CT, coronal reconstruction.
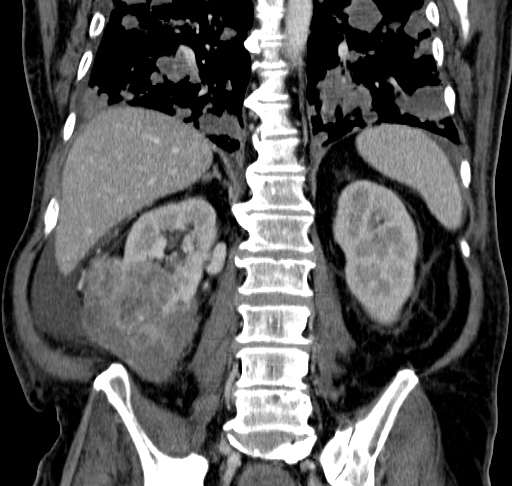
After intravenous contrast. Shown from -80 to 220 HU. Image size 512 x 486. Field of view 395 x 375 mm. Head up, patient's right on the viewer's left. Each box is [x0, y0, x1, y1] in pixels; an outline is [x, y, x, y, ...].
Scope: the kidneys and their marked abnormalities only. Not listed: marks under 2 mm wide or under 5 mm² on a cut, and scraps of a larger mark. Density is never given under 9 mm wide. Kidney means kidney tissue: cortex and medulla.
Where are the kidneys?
Right kidney tissue: outline [189, 198, 203, 198, 213, 207, 213, 209, 215, 210, 216, 235, 215, 240, 204, 261, 197, 291, 193, 294, 189, 302, 180, 300, 175, 297, 178, 292, 173, 286, 151, 286, 150, 278, 153, 278, 155, 276, 154, 275, 143, 274, 138, 269, 126, 266, 125, 248, 127, 237, 132, 226, 143, 214, 149, 210, 154, 209, 157, 206, 162, 206, 170, 202, 182, 202]. Left kidney tissue: [331, 177, 420, 328].
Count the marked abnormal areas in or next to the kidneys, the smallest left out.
One.
- 112 x 89 mm abnormality of the right kidney, outline [101, 258, 118, 258, 121, 262, 129, 267, 140, 269, 145, 274, 154, 274, 155, 277, 150, 280, 150, 284, 152, 286, 174, 286, 178, 293, 174, 296, 179, 299, 189, 301, 192, 294, 194, 292, 197, 293, 197, 302, 199, 307, 197, 308, 198, 310, 196, 319, 198, 322, 194, 329, 193, 335, 189, 343, 183, 349, 187, 355, 181, 357, 177, 361, 178, 365, 175, 369, 176, 370, 175, 375, 172, 378, 172, 381, 158, 384, 149, 381, 147, 378, 136, 375, 136, 372, 128, 364, 120, 361, 120, 357, 118, 355, 105, 351, 100, 344, 92, 344, 87, 337, 87, 332, 82, 327, 86, 322, 84, 321, 86, 316, 84, 315, 84, 311, 81, 308, 84, 302, 81, 294, 81, 290, 84, 286, 83, 274, 81, 269, 88, 267, 92, 259]; about 55 HU inside, darker than the nearby kidney tissue (about 80 HU).
No focal abnormality is marked in the left kidney on this image.